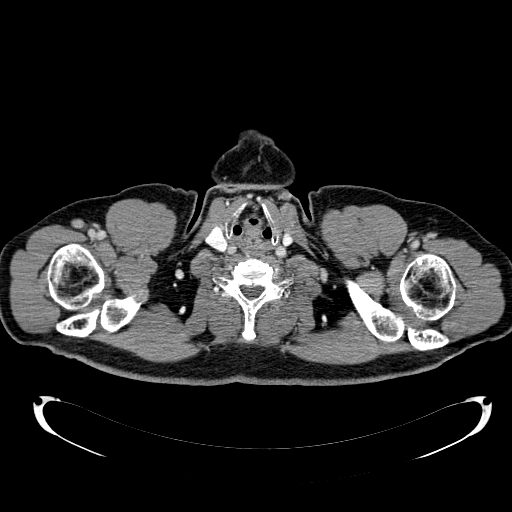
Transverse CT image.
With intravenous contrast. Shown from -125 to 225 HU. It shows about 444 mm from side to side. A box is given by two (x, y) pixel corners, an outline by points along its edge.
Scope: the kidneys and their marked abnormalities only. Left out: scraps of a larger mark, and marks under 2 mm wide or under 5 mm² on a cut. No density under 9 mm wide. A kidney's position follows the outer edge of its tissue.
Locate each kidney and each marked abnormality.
This slice is about 31 cm above the level of the kidneys and shows no kidney.